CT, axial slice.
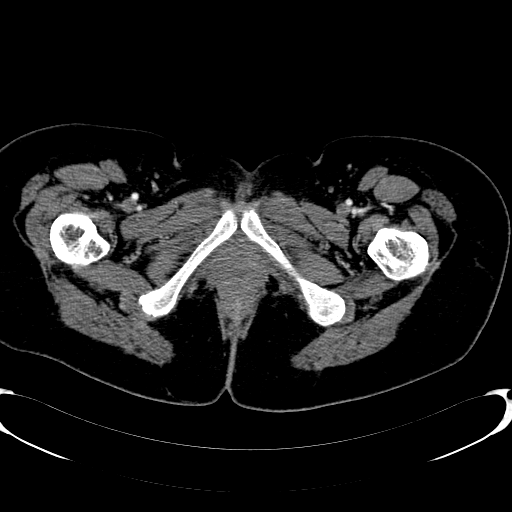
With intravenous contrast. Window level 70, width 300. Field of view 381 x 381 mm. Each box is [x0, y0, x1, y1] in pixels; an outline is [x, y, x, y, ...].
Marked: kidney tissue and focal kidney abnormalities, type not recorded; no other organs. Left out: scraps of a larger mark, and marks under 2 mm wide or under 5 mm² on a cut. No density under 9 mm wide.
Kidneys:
This slice is roughly 21 cm below the level of the kidneys and shows no kidney.